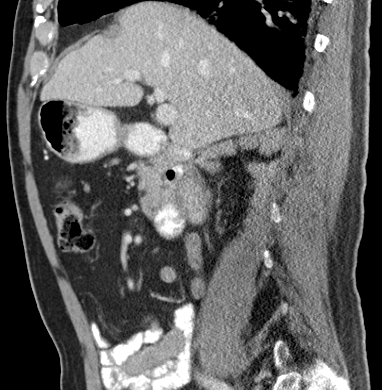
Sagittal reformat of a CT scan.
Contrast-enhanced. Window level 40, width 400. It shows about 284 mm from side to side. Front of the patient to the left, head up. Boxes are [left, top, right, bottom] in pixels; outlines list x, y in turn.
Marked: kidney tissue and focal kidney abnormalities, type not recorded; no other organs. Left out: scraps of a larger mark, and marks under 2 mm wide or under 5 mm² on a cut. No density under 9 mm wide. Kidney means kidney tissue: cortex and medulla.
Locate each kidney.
Right kidney tissue: [182, 188, 212, 225]; the outlined structure lies near the midline and may not be kidney.
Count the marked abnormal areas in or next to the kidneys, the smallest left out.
None.
The right kidney shows no marked focal abnormality here.